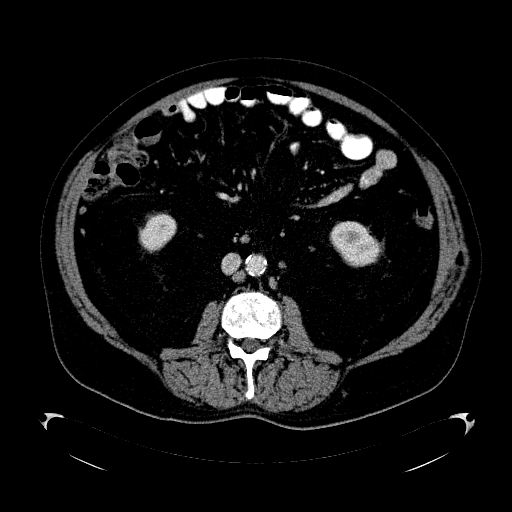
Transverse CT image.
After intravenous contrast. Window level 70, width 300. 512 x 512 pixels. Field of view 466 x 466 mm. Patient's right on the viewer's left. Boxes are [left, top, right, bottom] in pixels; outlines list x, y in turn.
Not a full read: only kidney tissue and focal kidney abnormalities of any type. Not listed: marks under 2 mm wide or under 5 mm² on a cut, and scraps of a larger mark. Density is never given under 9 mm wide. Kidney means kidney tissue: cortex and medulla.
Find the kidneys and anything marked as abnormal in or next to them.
Right kidney tissue: outline [159, 214, 168, 214, 173, 217, 176, 223, 176, 232, 172, 239, 162, 249, 156, 252, 148, 252, 140, 244, 139, 233, 141, 230, 146, 227, 146, 224, 151, 217]. Left kidney tissue: outline [345, 221, 362, 223, 367, 232, 377, 241, 379, 245, 378, 258, 369, 265, 351, 266, 346, 263, 343, 258, 332, 247, 332, 230, 334, 226, 338, 223].
No focal lesion is recorded in either kidney on this cut.